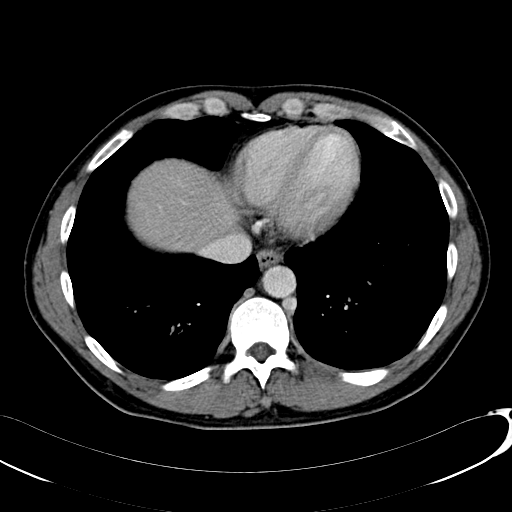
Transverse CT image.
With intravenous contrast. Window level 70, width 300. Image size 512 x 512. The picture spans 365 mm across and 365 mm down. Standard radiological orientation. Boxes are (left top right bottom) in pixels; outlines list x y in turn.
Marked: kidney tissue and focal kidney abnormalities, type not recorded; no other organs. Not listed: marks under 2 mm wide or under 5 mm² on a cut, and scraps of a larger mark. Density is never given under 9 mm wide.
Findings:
No kidney is on this slice, which lies roughly 6 cm above the level of the kidneys.